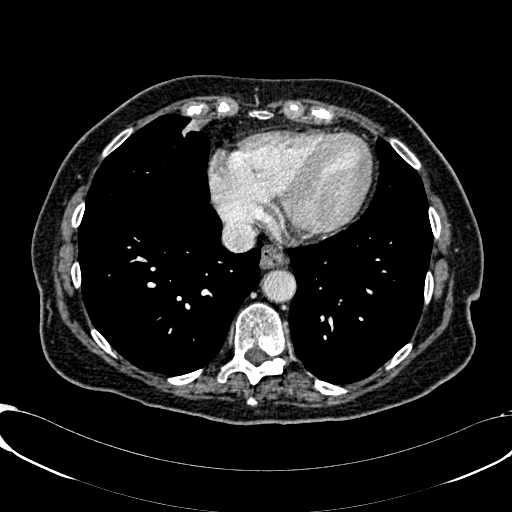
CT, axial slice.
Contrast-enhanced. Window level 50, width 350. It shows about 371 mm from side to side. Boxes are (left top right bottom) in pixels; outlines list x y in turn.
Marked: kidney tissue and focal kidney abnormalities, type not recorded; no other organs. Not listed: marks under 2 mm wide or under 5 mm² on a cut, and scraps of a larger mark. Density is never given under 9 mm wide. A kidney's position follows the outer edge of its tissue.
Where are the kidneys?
This slice is roughly 5 cm above the level of the kidneys and shows no kidney.
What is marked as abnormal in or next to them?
None.